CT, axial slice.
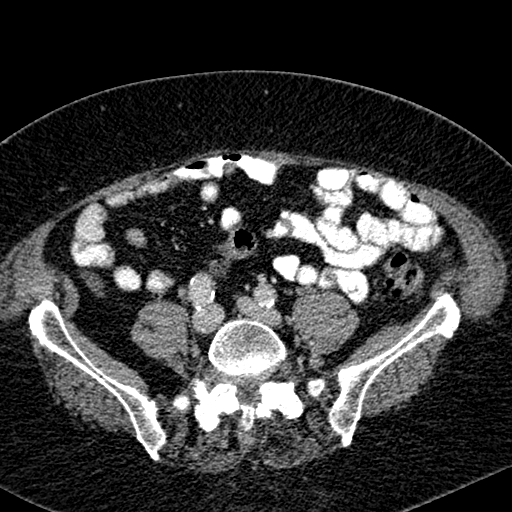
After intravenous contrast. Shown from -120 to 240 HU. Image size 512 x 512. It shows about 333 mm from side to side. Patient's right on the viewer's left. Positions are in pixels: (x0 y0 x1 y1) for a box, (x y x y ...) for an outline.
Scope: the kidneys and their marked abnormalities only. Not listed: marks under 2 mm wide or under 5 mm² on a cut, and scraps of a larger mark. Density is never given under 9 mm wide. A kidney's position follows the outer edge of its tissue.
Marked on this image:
The slice lies below the level of the kidneys, by roughly 4 cm; no kidney tissue is cut.